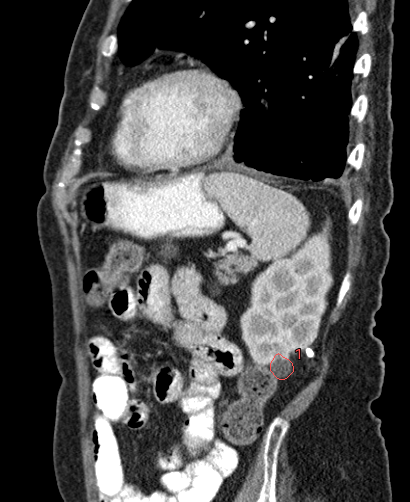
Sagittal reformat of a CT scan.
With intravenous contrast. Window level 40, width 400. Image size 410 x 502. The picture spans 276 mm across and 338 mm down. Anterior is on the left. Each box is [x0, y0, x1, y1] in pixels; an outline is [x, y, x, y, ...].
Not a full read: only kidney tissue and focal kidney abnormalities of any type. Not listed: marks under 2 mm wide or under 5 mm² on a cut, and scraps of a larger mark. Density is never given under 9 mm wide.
Left kidney tissue: outline [324, 230, 328, 230, 331, 237, 330, 247, 332, 285, 327, 297, 327, 308, 322, 319, 319, 332, 308, 347, 294, 352, 291, 355, 289, 362, 282, 359, 280, 356, 278, 356, 271, 365, 260, 364, 251, 357, 243, 340, 240, 324, 243, 314, 251, 303, 252, 283, 257, 276, 262, 273, 269, 265, 277, 261, 291, 257, 300, 250, 312, 236].
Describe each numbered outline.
1. The left kidney has a focal abnormality of 16 x 13 mm, lower third, mean about 5 HU, darker than the nearby kidney tissue (about 115 HU).